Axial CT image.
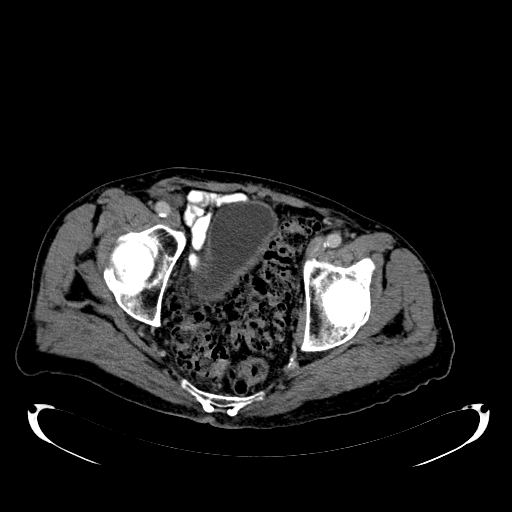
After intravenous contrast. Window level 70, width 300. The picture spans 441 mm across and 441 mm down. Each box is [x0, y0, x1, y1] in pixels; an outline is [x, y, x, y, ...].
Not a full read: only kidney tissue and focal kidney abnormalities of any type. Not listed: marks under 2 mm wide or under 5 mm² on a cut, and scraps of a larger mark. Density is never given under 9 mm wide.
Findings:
The slice lies below the level of the kidneys, by about 11 cm; no kidney tissue is cut.